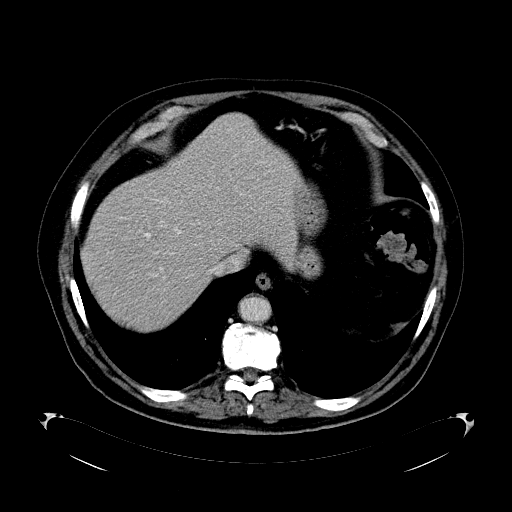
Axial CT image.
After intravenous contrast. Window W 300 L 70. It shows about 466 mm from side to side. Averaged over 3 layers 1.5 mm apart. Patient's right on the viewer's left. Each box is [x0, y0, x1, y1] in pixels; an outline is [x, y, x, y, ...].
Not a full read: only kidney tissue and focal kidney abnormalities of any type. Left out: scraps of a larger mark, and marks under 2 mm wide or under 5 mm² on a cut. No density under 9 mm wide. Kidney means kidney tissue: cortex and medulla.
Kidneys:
This slice is about 8 cm above the level of the kidneys and shows no kidney.